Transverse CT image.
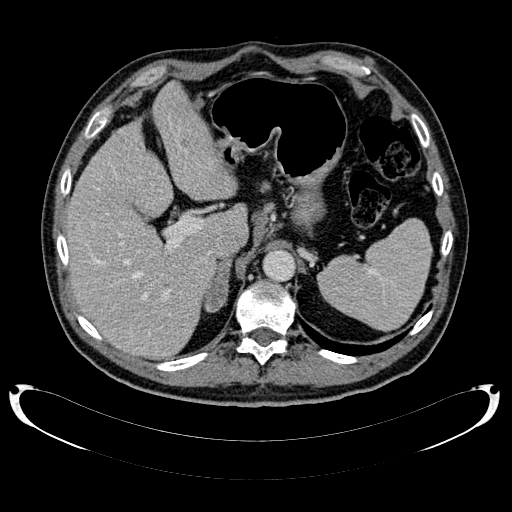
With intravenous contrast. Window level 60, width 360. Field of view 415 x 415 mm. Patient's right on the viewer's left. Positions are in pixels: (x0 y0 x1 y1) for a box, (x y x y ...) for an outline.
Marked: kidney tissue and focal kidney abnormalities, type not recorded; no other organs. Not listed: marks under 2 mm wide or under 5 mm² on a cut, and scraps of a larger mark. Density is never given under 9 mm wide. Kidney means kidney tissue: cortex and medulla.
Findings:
This slice is less than 3 cm above the level of the kidneys and shows no kidney.